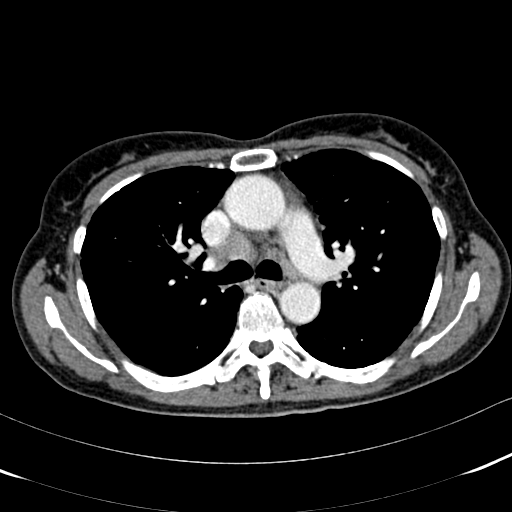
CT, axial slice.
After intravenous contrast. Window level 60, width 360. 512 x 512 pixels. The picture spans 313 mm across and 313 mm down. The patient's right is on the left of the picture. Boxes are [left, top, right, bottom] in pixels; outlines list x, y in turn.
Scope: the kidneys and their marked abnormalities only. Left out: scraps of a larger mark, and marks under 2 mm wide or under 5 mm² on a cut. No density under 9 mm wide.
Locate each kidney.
This slice is roughly 14 cm above the level of the kidneys and shows no kidney.
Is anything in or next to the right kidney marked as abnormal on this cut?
No.
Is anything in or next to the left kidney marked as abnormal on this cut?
No.